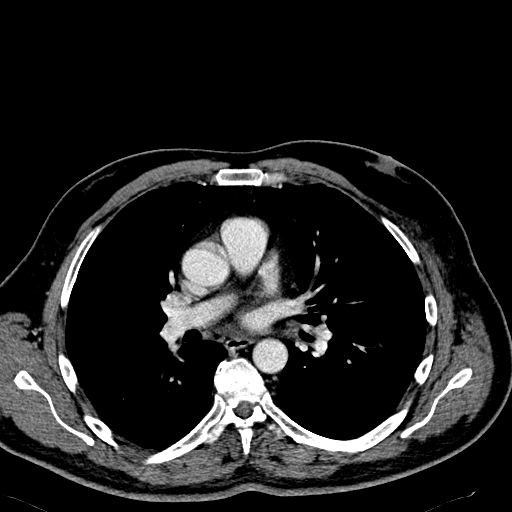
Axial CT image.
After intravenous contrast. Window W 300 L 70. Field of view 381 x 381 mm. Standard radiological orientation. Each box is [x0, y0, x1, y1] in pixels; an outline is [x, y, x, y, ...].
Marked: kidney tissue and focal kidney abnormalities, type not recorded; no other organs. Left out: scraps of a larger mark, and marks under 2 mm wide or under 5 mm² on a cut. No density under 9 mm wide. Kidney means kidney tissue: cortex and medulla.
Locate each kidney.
No kidney is on this slice, which lies roughly 14 cm above the level of the kidneys.
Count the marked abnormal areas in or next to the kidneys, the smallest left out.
None.